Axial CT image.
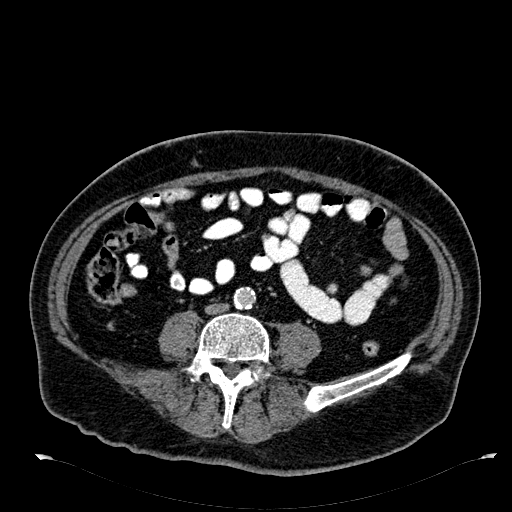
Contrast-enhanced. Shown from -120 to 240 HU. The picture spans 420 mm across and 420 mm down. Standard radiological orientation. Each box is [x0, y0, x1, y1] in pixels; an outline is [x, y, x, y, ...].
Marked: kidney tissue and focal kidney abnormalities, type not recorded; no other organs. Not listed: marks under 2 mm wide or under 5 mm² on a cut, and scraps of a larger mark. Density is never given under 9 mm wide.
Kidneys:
No kidney is on this slice, which lies roughly 4 cm below the level of the kidneys.